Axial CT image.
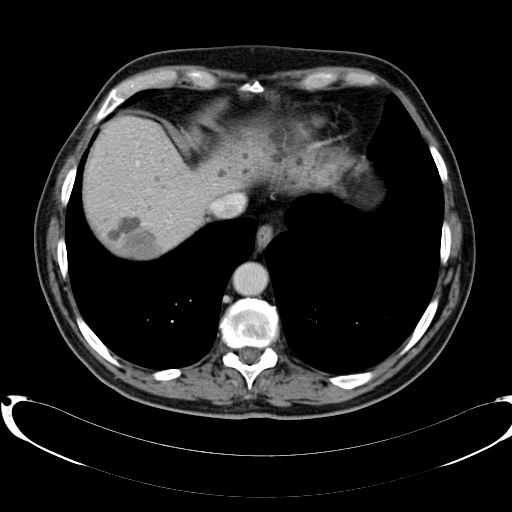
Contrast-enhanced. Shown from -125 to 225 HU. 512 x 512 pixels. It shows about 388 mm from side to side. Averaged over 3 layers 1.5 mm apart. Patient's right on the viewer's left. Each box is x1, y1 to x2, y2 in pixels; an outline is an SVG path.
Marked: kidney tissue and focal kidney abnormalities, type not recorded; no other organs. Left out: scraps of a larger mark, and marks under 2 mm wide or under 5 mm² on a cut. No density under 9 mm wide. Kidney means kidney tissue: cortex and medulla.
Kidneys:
The slice lies above the level of the kidneys, by roughly 7 cm; no kidney tissue is cut.